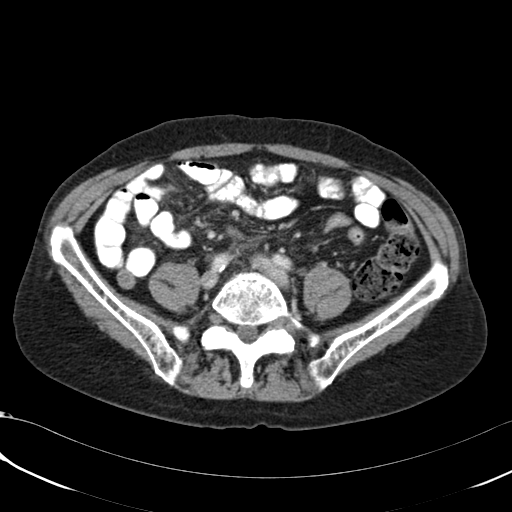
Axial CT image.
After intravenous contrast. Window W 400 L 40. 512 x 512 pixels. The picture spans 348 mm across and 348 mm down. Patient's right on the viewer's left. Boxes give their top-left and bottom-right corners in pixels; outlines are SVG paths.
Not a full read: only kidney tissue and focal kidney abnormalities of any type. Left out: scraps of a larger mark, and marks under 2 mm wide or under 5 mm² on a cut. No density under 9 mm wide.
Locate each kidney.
No kidney is on this slice, which lies roughly 3 cm below the level of the kidneys.
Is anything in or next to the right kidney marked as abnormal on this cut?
No.
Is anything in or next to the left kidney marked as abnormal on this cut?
No.